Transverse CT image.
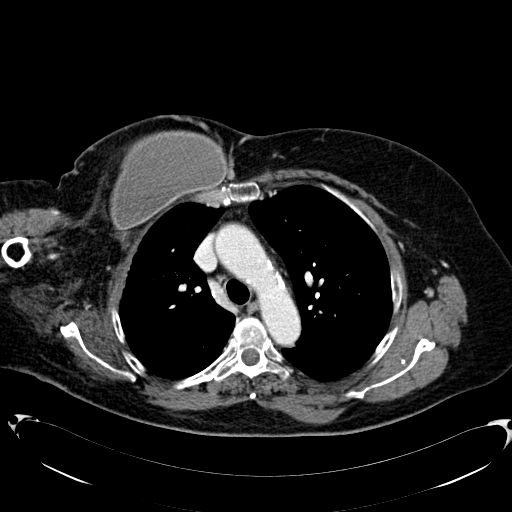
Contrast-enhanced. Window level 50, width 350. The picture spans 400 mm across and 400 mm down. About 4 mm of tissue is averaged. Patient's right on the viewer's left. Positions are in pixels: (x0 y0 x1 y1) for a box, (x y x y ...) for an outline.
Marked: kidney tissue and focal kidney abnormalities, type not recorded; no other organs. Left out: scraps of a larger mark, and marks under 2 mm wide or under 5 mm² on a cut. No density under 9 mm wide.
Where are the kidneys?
This slice is roughly 18 cm above the level of the kidneys and shows no kidney.
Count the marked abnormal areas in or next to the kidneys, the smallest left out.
None.